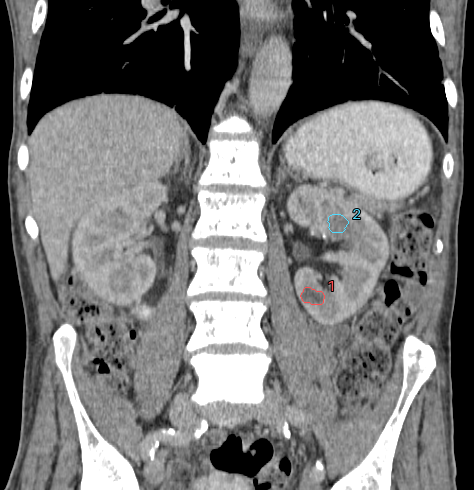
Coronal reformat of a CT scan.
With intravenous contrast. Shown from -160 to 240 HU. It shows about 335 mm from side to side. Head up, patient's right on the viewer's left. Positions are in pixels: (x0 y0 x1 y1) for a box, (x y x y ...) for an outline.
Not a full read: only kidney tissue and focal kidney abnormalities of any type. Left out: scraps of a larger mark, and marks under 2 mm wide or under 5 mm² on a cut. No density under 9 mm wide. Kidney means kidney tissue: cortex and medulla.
Right kidney (69 183 170 309). Left kidney (284 183 391 327).
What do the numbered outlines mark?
1. The left kidney has an abnormality of 15 by 12 mm, medial lower pole, about 5 HU inside, close to water in density.
2. 13 by 12 mm abnormality of the left kidney, mean about 40 HU, lower than the kidney tissue beside it (about 75 HU).